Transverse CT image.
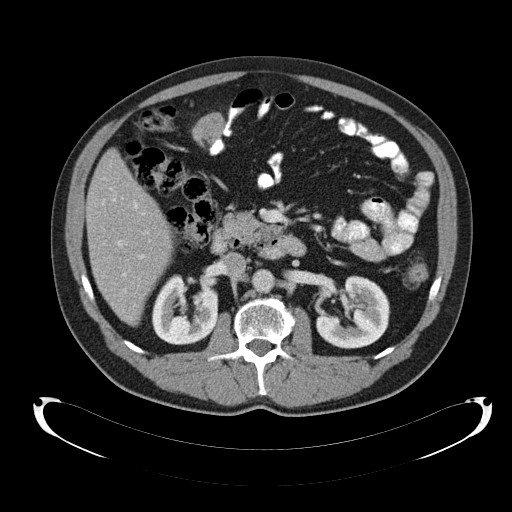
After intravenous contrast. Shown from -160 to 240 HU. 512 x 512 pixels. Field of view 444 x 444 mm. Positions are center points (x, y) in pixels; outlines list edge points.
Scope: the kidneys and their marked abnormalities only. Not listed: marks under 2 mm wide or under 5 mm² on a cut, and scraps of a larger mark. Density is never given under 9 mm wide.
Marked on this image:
Right kidney tissue: outline (175, 275) (179, 275) (183, 280) (184, 293) (174, 306) (173, 315) (175, 317) (182, 317) (190, 323) (191, 323) (195, 317) (195, 312) (197, 318) (197, 294) (204, 289) (213, 290) (218, 298) (217, 323) (215, 327) (204, 339) (189, 345) (170, 344) (162, 340) (156, 334) (153, 327) (153, 312) (156, 300) (168, 280). Left kidney tissue: outline (349, 277) (362, 277) (377, 284) (386, 294) (390, 307) (389, 321) (386, 330) (377, 341) (366, 347) (342, 348) (335, 346) (325, 340) (319, 334) (316, 326) (317, 318) (321, 316) (334, 316) (340, 320) (340, 324) (345, 328) (350, 325) (353, 327) (356, 326) (357, 323) (353, 319) (353, 315) (357, 311) (357, 309) (363, 310) (366, 307) (366, 305) (363, 302) (355, 302) (346, 293) (345, 283), cut through its middle third.
No focal abnormality is recorded in either kidney on this cut.